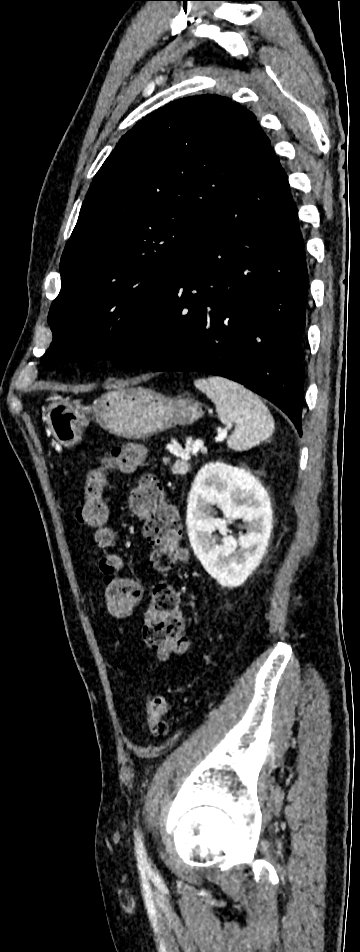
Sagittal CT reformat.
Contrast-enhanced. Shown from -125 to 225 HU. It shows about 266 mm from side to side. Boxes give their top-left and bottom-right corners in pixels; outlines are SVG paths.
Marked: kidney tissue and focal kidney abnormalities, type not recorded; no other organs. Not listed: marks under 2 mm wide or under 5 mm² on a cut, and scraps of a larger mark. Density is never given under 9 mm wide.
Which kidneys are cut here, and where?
Left kidney x1=184 y1=460 x2=275 y2=590.
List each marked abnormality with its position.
No lesion is recorded in the left kidney on this cut.